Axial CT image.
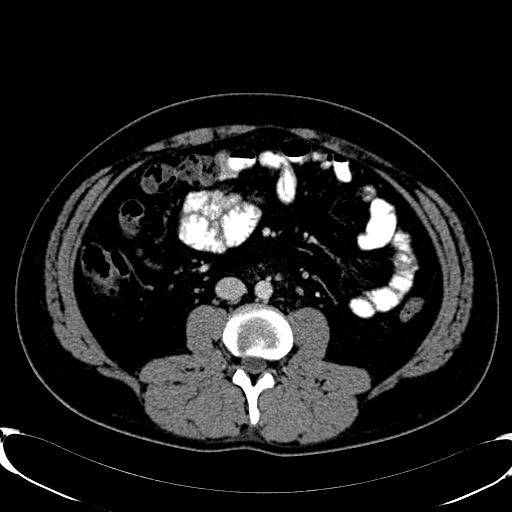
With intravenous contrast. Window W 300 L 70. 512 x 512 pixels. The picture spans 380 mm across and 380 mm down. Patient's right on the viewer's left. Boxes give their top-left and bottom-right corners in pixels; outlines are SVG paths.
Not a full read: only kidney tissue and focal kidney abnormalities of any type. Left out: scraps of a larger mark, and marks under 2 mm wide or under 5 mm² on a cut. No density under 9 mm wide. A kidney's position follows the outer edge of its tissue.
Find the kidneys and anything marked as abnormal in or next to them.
No kidney is on this slice, which lies less than 3 cm below the level of the kidneys.